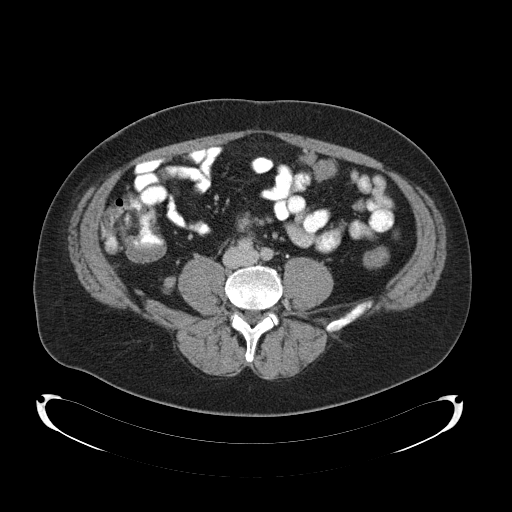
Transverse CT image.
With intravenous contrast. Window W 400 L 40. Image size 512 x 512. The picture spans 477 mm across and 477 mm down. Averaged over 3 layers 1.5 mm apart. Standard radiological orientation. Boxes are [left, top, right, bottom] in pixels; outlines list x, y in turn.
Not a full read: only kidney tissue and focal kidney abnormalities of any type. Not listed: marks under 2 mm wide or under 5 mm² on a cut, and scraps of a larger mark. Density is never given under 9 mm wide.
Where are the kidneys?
This slice is about 5 cm below the level of the kidneys and shows no kidney.
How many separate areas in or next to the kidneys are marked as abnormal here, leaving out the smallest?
None.